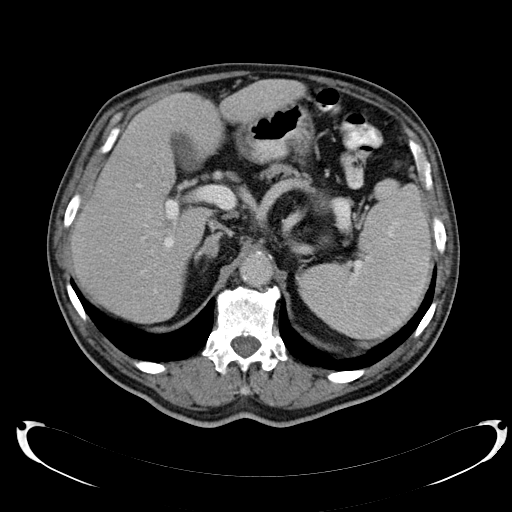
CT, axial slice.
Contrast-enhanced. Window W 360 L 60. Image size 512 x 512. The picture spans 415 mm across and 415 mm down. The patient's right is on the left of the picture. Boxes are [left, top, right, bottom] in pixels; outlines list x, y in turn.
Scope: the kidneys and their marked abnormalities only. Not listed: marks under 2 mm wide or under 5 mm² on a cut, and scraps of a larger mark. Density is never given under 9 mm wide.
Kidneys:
This slice is less than 3 cm above the level of the kidneys and shows no kidney.